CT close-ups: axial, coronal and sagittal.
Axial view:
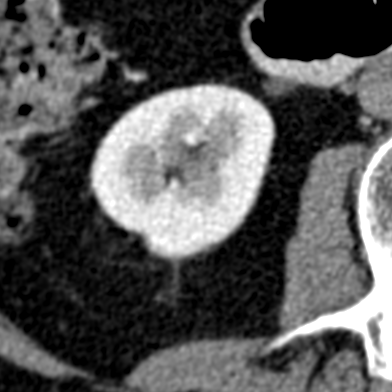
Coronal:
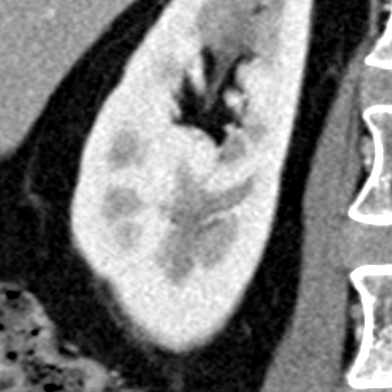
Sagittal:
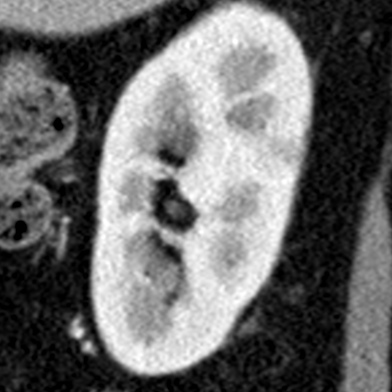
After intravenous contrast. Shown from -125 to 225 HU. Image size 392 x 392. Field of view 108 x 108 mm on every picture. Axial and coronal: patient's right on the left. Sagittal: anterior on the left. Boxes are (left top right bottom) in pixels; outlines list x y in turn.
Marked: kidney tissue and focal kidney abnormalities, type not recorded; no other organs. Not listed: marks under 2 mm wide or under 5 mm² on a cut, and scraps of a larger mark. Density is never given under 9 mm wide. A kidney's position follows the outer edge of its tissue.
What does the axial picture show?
Right kidney tissue: outline (204 84 221 84 241 90 248 97 254 98 258 104 265 106 273 125 274 138 269 153 267 171 259 183 254 202 250 205 245 219 238 225 237 229 228 235 224 241 208 246 203 252 175 258 153 252 150 244 140 234 126 230 102 210 98 194 93 190 93 164 98 158 103 140 111 134 112 128 125 115 130 114 136 106 148 103 151 98 168 94 173 89 199 87); the slice crosses its lower pole.
The right kidney shows no marked focal lesion here.
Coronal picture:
Right kidney tissue: outline (173 0 311 0 311 32 302 69 297 113 293 120 286 153 282 159 277 201 266 243 232 315 211 338 201 344 184 349 158 342 137 328 126 315 109 283 98 274 82 253 72 229 73 198 79 183 83 151 92 129 103 107 120 84 124 70 136 49 149 35) (partly outside the picture).
No focal lesion is recorded in the right kidney on this cut.
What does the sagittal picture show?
Right kidney tissue: outline (232 5 251 5 280 16 292 29 308 61 308 130 303 149 298 157 295 194 287 211 281 251 265 284 244 306 223 343 210 355 183 371 157 375 139 374 125 369 117 362 98 326 95 312 92 266 98 233 98 185 107 134 120 100 141 69 171 42 177 40 204 18).
No focal lesion is recorded in the right kidney on this cut.